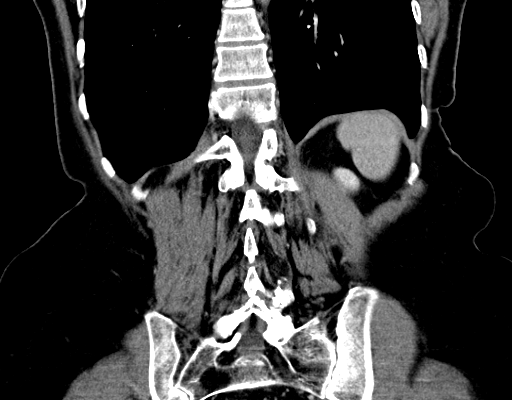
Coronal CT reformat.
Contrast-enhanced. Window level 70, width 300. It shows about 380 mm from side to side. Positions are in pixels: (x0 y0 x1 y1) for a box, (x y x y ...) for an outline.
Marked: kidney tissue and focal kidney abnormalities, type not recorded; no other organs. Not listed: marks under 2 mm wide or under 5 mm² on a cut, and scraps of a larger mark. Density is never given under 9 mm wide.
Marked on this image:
The right kidney is not seen on this cut. Left kidney tissue: (332 166 362 194).
The left kidney shows no marked abnormality here.